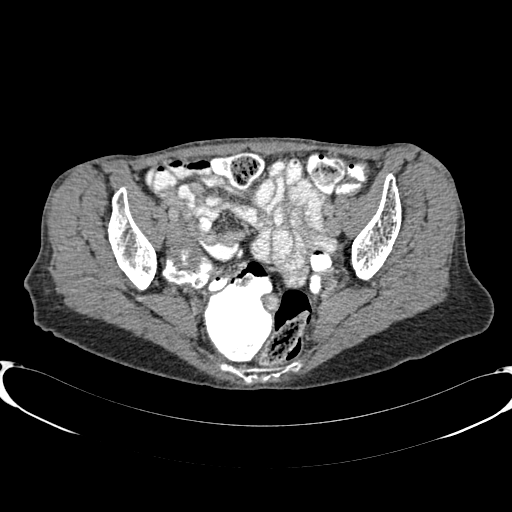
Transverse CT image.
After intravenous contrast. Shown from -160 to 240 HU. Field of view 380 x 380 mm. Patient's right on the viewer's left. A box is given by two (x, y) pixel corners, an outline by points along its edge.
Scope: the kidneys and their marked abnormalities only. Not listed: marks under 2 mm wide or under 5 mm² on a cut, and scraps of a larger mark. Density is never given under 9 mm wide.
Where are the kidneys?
No kidney is on this slice, which lies about 10 cm below the level of the kidneys.
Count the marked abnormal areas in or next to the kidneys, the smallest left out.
None.